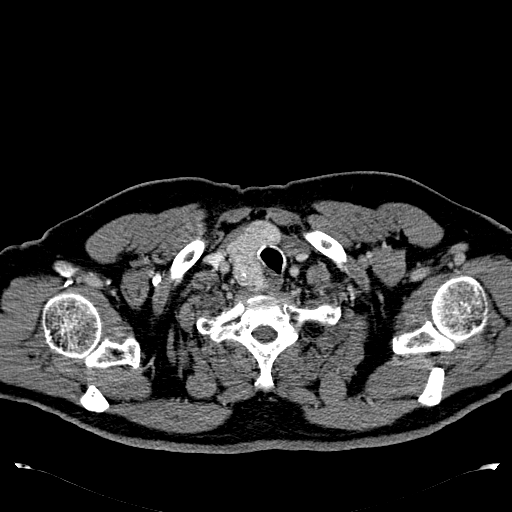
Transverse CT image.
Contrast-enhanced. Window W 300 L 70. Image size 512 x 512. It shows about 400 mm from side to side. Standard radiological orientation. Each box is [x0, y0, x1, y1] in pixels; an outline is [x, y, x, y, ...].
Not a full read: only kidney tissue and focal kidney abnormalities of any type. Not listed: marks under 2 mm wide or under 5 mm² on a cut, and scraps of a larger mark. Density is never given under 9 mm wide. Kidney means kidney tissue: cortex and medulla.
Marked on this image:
This slice is about 28 cm above the level of the kidneys and shows no kidney.